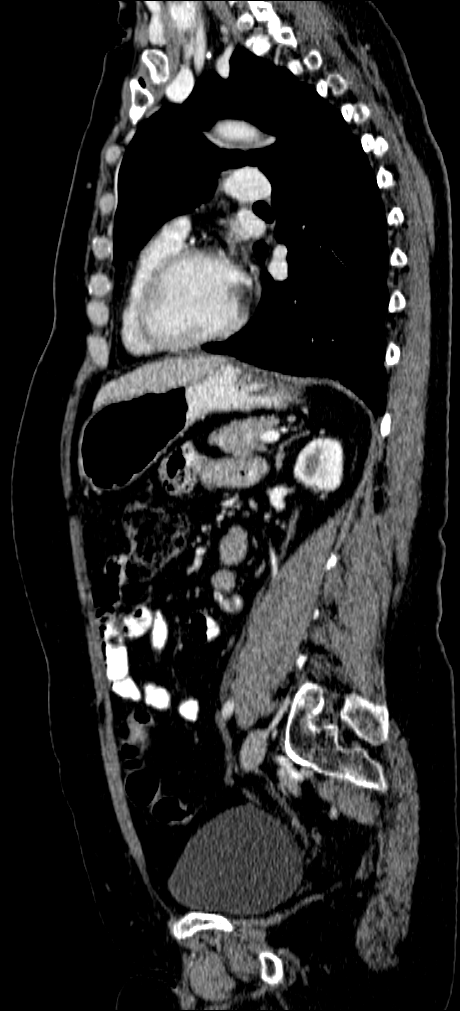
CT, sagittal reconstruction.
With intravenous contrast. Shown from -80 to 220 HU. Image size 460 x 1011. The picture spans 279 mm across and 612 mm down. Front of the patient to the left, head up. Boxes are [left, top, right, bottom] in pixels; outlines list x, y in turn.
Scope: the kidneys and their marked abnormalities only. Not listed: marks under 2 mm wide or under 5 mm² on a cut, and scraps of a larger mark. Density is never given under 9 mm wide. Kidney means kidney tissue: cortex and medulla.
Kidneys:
Left kidney tissue: [292, 434, 344, 495].
No focal abnormality is marked in the left kidney on this image.